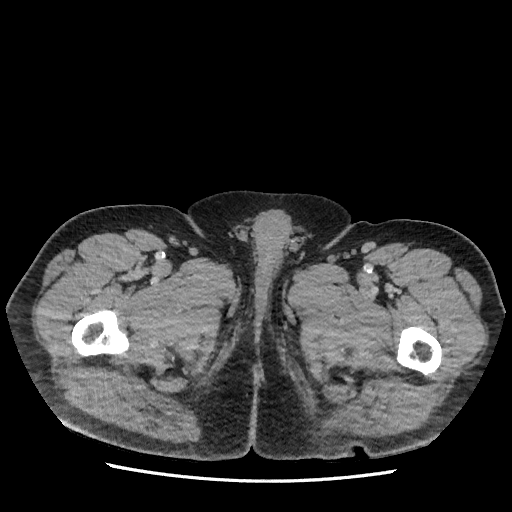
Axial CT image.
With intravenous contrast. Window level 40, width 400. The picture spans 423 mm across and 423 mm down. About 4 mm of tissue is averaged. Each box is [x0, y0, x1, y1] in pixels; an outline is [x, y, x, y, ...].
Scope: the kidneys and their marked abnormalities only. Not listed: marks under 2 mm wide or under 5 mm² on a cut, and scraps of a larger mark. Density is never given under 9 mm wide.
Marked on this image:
No kidney is on this slice, which lies roughly 22 cm below the level of the kidneys.